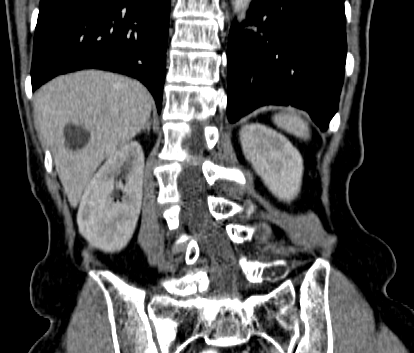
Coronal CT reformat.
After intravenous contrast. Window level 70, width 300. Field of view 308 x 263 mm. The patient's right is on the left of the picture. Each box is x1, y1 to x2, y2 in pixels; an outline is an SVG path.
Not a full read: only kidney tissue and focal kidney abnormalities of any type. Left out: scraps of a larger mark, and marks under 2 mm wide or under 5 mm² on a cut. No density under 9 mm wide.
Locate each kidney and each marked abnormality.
Right kidney x1=75 y1=139 x2=146 y2=255. Left kidney tissue: x1=238 y1=121 x2=307 y2=204.
No focal abnormality is marked in either kidney on this image.